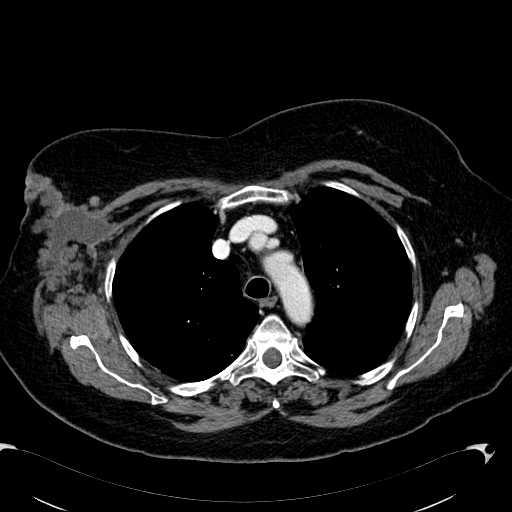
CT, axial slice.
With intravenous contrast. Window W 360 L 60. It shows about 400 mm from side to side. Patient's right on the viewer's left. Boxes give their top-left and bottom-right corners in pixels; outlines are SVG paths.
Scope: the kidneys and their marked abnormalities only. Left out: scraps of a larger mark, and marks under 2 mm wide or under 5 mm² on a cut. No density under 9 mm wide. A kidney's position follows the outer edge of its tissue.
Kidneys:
This slice is about 18 cm above the level of the kidneys and shows no kidney.